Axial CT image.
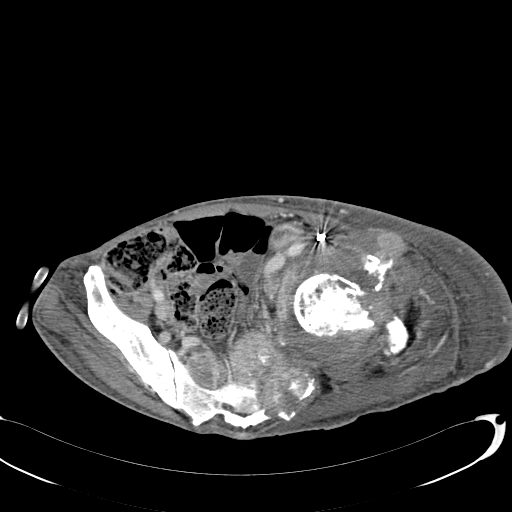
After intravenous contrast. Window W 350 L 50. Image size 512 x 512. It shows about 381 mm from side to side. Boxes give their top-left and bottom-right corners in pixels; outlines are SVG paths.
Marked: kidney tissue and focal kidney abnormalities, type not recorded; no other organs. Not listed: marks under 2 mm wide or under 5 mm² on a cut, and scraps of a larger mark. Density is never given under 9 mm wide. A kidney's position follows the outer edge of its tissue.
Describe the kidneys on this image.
This slice is about 7 cm below the level of the kidney and shows no kidney.